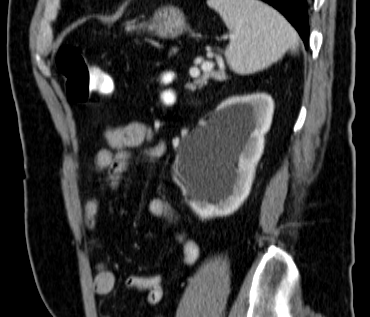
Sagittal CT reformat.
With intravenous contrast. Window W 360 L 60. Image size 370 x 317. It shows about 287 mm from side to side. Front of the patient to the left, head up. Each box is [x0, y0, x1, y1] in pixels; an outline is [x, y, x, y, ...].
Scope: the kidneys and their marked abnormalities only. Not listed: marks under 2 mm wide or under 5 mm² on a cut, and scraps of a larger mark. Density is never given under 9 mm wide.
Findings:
Left kidney tissue: [187, 91, 276, 220].
No lesion is recorded in the left kidney on this cut.